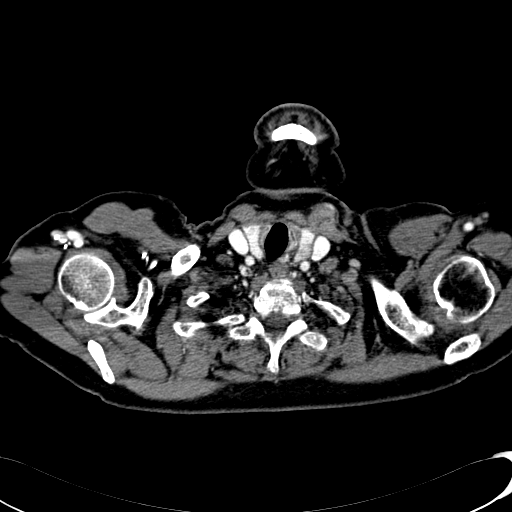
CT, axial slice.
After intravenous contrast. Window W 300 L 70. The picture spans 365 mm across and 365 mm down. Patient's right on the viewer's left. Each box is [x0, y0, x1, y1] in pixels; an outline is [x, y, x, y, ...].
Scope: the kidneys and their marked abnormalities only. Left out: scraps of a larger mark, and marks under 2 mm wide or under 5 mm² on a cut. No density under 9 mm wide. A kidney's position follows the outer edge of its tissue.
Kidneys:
This slice is about 24 cm above the level of the kidneys and shows no kidney.